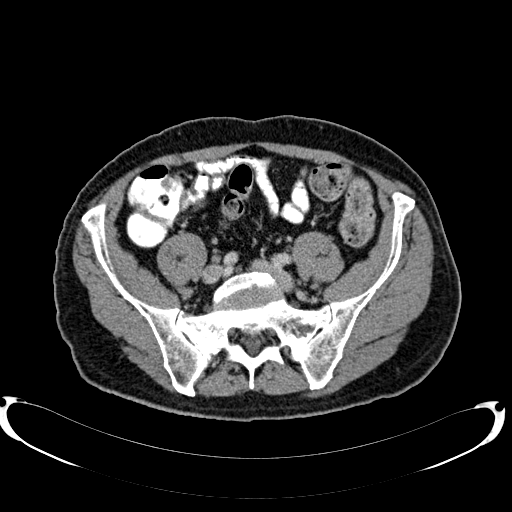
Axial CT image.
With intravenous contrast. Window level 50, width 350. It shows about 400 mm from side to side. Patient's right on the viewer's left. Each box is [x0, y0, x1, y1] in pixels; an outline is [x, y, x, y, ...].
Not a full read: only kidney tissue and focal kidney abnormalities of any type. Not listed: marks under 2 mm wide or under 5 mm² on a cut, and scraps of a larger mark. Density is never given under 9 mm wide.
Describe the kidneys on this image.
The slice lies below the level of the kidneys, by about 7 cm; no kidney tissue is cut.